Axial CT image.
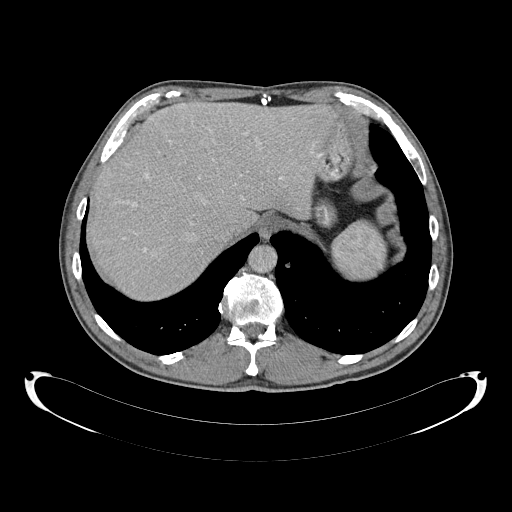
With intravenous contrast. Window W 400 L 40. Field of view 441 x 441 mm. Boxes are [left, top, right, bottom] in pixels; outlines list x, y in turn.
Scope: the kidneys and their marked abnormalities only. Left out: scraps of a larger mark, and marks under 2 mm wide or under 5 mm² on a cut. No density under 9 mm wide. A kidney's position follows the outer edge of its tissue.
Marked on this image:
This slice is about 3 cm above the level of the kidneys and shows no kidney.